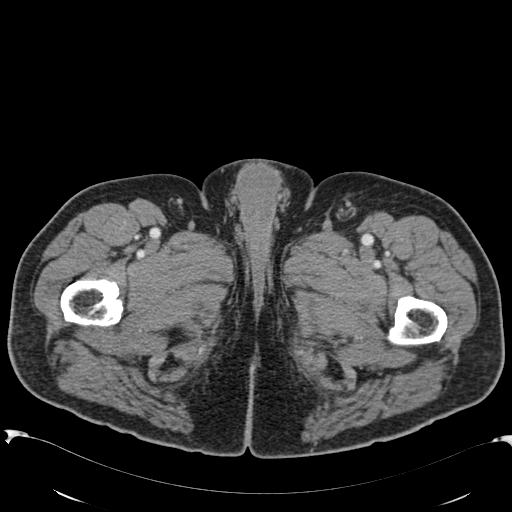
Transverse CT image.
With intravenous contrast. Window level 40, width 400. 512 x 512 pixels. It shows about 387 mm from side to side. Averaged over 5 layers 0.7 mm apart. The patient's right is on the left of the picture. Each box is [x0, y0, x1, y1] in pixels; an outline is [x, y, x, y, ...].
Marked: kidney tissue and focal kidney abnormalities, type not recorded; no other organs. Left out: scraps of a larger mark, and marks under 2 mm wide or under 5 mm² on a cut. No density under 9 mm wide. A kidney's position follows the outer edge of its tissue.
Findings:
No kidney is on this slice, which lies about 25 cm below the level of the kidneys.